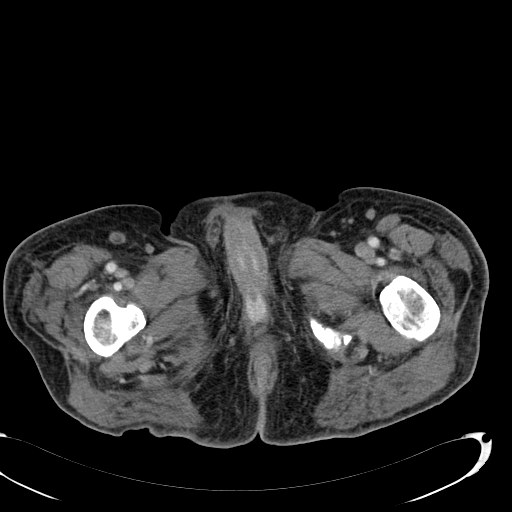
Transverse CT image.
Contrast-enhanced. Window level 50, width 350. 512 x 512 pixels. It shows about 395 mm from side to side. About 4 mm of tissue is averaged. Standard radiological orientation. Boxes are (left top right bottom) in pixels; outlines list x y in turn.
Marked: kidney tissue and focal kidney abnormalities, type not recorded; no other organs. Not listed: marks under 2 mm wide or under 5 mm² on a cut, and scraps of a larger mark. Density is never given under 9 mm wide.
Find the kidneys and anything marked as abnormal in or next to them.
No kidney is on this slice, which lies about 19 cm below the level of the kidneys.